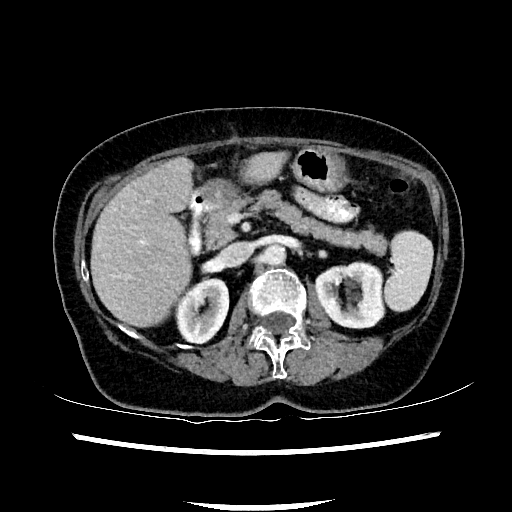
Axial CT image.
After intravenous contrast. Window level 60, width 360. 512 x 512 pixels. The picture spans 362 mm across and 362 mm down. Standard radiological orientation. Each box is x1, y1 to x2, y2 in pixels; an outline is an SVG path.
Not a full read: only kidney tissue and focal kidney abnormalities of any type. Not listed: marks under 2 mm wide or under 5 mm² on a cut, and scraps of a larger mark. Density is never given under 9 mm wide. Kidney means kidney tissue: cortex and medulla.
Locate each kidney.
Right kidney x1=175 y1=278 x2=231 y2=346, at the level of its upper pole. Left kidney tissue: x1=314 y1=261 x2=386 y2=331.
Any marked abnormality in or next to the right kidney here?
None to list on this cut.
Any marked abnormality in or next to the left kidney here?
No. No focal abnormality is marked in the left kidney on this image.